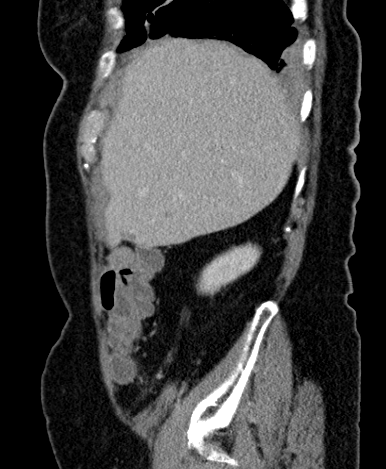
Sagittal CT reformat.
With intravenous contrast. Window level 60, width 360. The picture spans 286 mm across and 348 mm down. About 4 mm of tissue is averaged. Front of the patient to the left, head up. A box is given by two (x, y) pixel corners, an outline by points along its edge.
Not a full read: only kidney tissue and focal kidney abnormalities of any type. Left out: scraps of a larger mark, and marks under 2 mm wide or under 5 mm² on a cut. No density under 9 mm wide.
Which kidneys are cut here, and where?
Right kidney tissue: outline (237, 246) (252, 246) (257, 251) (257, 260) (250, 270) (237, 277) (235, 280) (226, 283) (216, 292) (205, 293) (201, 291) (199, 278) (206, 268) (217, 257) (227, 253).
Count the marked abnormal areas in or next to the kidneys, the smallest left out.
None.
No focal abnormality is marked in the right kidney on this image.